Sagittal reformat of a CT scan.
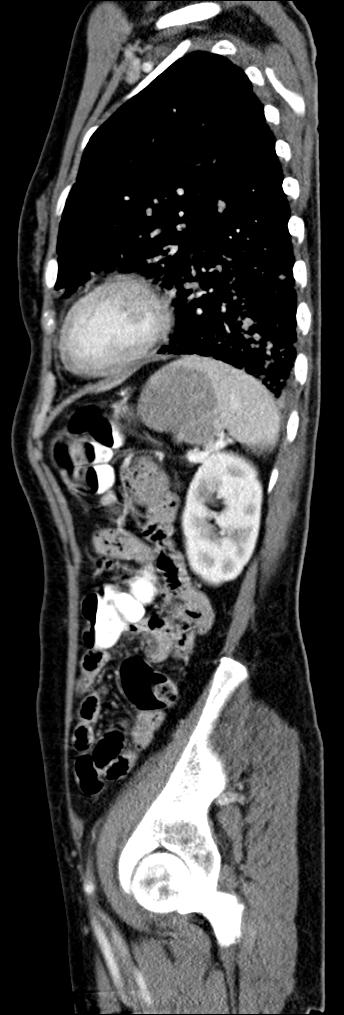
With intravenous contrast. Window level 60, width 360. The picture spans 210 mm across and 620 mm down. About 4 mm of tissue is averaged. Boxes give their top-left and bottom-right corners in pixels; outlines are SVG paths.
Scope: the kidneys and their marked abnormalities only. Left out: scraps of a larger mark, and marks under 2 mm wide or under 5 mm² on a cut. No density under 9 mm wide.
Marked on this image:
Left kidney tissue: outline M220 450H225L240 456L248 461L255 468L257 477L262 488L261 518L260 529L256 541L255 550L250 561L244 567L241 573L231 580L219 584H209L192 569L189 563L186 551L182 517L187 500L188 489L193 477L205 459L210 454Z.
No focal abnormality is marked in the left kidney on this image.